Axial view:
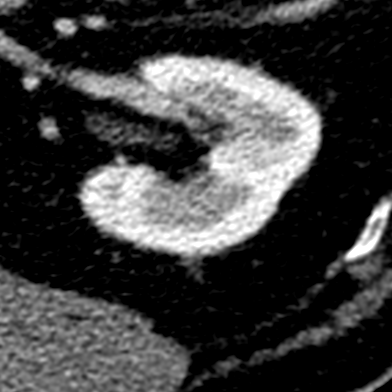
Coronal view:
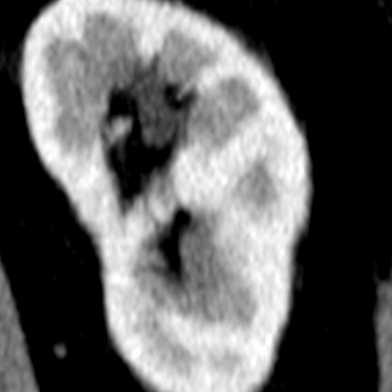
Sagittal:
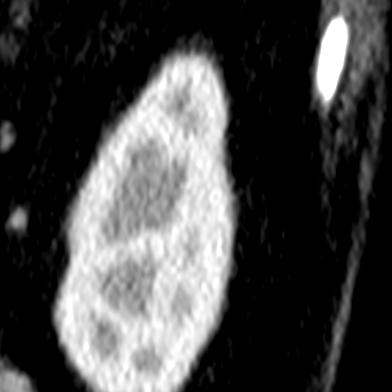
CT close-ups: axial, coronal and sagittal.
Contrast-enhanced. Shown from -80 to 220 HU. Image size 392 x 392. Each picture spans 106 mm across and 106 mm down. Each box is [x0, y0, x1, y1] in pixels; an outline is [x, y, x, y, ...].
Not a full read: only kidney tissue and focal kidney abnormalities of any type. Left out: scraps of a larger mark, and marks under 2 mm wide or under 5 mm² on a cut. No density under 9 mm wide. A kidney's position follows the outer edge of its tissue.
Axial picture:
Left kidney [78, 52, 325, 261]; the slice crosses its mid portion.
The left kidney shows no marked focal lesion here.
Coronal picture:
Left kidney [17, 0, 314, 391].
No focal abnormality is marked in the left kidney on this image.
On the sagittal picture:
Left kidney tissue: [51, 51, 239, 391].
The left kidney shows no marked focal lesion here.